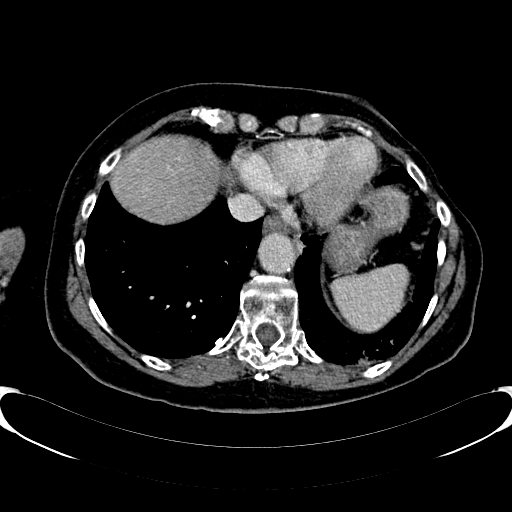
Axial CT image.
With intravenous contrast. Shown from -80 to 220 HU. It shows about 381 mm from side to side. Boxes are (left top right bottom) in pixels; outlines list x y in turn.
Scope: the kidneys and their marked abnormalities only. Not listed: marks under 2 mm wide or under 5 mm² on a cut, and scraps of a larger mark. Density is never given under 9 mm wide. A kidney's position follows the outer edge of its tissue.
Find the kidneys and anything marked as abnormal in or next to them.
The slice lies above the level of the kidneys, by less than 3 cm; no kidney tissue is cut.